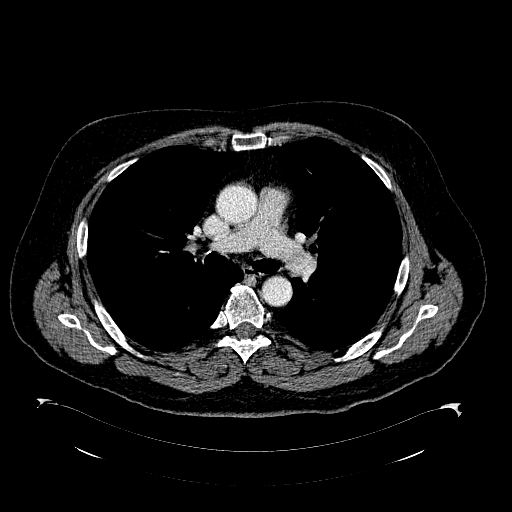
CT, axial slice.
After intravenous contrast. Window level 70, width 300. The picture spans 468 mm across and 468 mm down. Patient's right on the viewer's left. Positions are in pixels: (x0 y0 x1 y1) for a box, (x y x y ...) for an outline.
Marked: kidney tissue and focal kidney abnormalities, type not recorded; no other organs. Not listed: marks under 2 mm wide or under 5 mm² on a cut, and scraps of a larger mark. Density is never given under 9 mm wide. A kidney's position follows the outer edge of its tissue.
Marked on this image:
This slice is roughly 15 cm above the level of the kidneys and shows no kidney.